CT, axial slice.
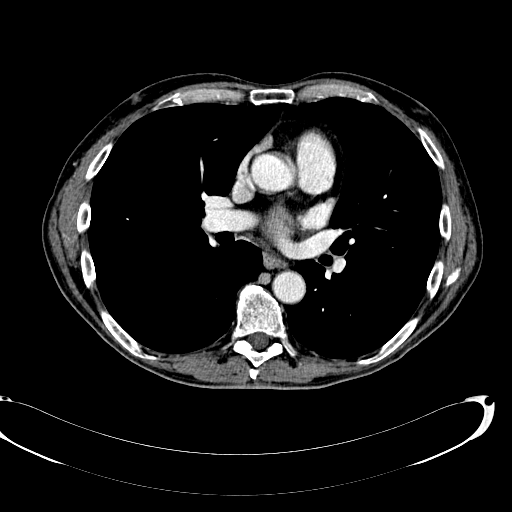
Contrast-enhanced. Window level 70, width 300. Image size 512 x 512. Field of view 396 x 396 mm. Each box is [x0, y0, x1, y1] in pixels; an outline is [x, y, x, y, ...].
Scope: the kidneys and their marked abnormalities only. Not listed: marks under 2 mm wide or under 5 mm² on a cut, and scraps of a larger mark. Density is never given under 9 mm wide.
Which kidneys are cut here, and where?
The slice lies above the level of the kidney, by roughly 12 cm; no kidney tissue is cut.
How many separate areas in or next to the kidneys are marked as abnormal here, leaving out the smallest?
None.